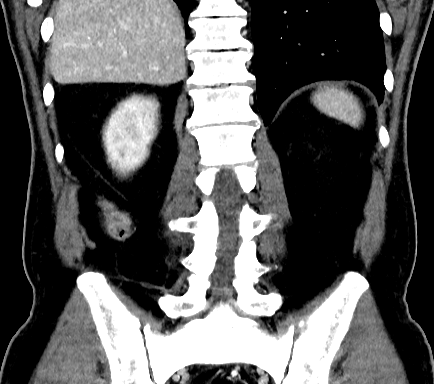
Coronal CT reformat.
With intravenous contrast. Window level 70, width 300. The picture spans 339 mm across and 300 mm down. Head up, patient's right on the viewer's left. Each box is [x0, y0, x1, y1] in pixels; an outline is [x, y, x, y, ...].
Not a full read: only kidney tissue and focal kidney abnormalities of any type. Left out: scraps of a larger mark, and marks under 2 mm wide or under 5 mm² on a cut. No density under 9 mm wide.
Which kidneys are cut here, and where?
Right kidney tissue: [99, 93, 162, 175]. The left kidney is not seen on this cut.
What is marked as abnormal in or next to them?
No focal abnormality is recorded in the right kidney on this cut.